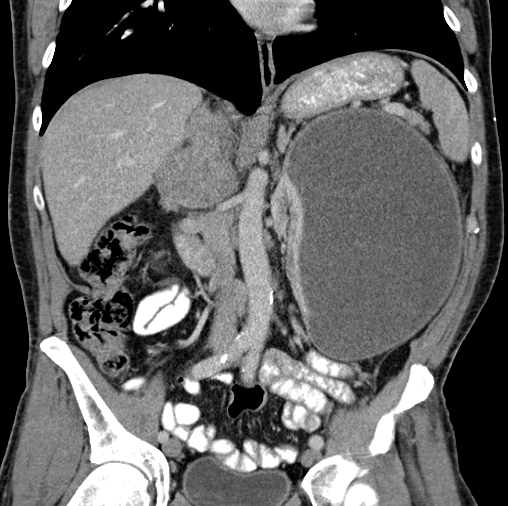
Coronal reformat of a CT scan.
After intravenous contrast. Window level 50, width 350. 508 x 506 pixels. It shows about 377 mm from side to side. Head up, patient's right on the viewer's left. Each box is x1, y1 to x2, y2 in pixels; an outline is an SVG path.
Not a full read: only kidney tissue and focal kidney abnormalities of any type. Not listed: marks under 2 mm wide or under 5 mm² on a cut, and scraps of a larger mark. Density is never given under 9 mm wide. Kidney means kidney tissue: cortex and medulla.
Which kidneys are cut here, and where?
No right kidney on this image. Left kidney tissue: outline M284 172H287L291 177L303 201L298 251L302 278L301 290L305 297V303L307 305L306 318L303 317L297 304L288 279L285 239L283 236L281 237L276 232L274 226V218L271 210L272 198Z.
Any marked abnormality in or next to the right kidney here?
No.
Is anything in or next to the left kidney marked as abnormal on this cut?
Yes. The left kidney has a focal lesion of 188 mm, outline M343 109L379 110L400 119L417 131L427 141L453 180L456 187L462 215V230L460 237L462 248L461 259L455 280L443 303L432 318L421 328L418 333L374 357L361 359L357 361H342L326 355L307 336L305 319L307 314V306L304 303L305 299L301 291L302 281L298 254L303 203L295 185L285 170V164L289 158L294 142L300 132L313 119Z; average density 15 HU, close to water in density.